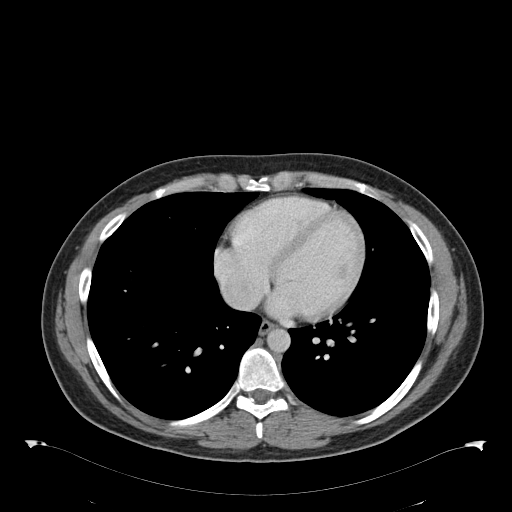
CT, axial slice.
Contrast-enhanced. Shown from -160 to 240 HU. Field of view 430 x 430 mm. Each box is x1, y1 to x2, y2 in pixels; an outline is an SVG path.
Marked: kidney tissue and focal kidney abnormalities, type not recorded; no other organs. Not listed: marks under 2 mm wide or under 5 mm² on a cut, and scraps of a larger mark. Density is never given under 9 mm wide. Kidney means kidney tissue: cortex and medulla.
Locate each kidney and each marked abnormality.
The slice lies above the level of the kidneys, by roughly 10 cm; no kidney tissue is cut.